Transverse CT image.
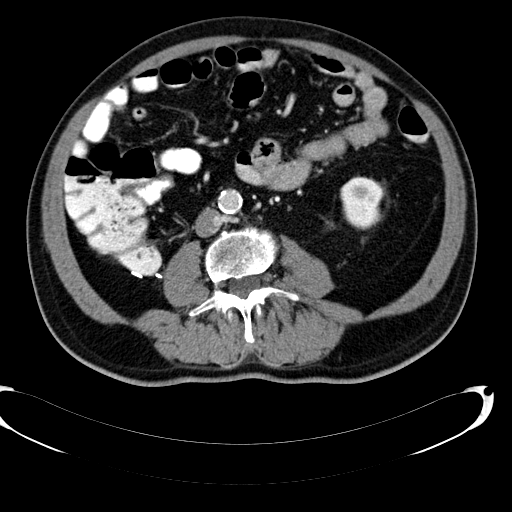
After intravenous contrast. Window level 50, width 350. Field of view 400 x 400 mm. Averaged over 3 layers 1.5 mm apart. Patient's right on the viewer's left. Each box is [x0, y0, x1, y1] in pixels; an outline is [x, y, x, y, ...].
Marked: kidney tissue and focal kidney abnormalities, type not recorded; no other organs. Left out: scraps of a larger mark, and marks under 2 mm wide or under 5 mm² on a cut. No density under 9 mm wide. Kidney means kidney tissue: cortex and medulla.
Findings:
The right kidney is not seen on this cut. Left kidney [340, 175, 385, 230]; the slice crosses its lower third.
No lesion is recorded in the left kidney on this cut.